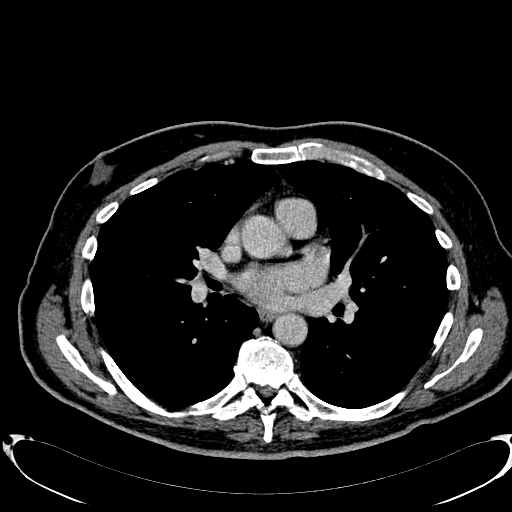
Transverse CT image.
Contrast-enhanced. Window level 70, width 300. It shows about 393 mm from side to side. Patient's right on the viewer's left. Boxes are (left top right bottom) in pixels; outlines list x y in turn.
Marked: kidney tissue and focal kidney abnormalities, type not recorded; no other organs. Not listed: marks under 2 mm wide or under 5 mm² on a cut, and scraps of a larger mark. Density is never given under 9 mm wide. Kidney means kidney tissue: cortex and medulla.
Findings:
The slice lies above the level of the kidneys, by roughly 15 cm; no kidney tissue is cut.